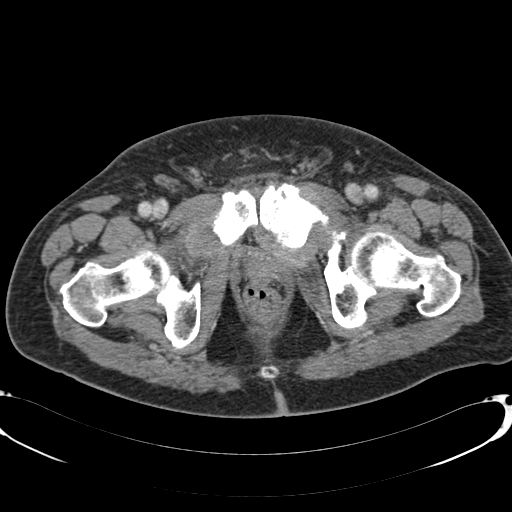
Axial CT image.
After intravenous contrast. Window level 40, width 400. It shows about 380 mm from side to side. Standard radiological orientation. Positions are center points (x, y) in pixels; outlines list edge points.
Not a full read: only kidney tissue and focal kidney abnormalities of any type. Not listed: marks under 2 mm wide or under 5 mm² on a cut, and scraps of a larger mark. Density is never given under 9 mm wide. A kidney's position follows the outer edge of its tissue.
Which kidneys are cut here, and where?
No kidney is on this slice, which lies roughly 19 cm below the level of the kidneys.
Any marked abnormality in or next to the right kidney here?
No.
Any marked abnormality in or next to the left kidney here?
No.